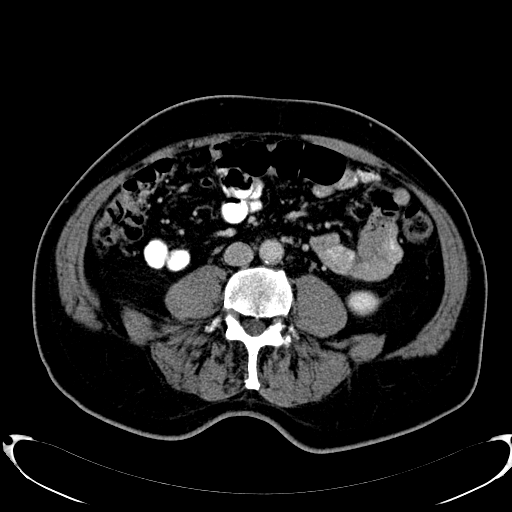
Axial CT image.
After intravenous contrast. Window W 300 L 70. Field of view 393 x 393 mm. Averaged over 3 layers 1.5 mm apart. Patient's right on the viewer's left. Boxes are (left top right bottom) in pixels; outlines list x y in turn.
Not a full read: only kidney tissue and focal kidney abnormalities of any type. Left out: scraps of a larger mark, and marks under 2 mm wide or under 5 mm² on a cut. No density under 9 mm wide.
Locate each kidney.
The right kidney is not seen on this cut. Left kidney tissue: outline (357 292 367 292 374 294 379 300 377 309 372 311 371 313 365 315 357 314 355 311 353 311 352 308 349 306 349 297 353 293), cut through its lower pole.
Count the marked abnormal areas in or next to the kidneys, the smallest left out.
None.
The left kidney shows no marked focal abnormality here.